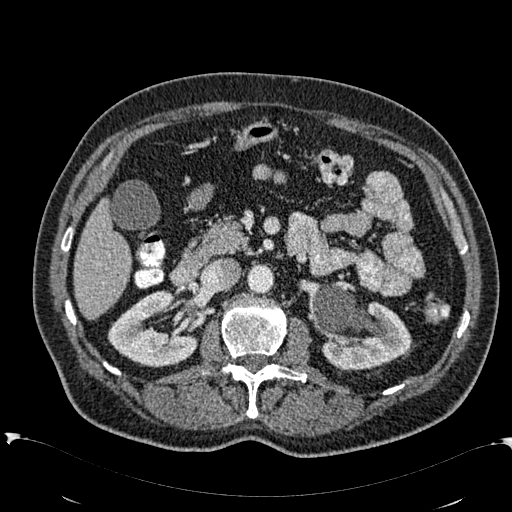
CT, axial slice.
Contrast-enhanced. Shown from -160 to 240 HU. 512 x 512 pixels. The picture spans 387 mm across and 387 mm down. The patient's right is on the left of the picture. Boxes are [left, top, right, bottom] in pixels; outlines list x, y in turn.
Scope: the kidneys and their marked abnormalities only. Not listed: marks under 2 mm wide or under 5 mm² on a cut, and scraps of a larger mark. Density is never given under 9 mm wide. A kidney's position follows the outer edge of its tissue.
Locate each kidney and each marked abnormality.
Right kidney tissue: outline [155, 292, 169, 293, 174, 301, 166, 310, 144, 320, 140, 324, 140, 328, 142, 330, 151, 328, 154, 331, 160, 333, 162, 343, 165, 346, 166, 346, 173, 337, 193, 336, 197, 339, 196, 349, 186, 359, 172, 365, 151, 366, 134, 361, 123, 355, 111, 345, 108, 338, 108, 332, 111, 325, 122, 314, 142, 298], cut through its mid portion. Left kidney tissue: outline [370, 303, 381, 304, 400, 318, 409, 332, 409, 350, 404, 355, 394, 360, 391, 360, 388, 363, 375, 366, 374, 368, 348, 370, 337, 368, 325, 358, 323, 352, 323, 345, 325, 343, 332, 341, 346, 348, 354, 347, 356, 345, 359, 345, 362, 340, 371, 339, 373, 337, 381, 337, 385, 334, 385, 329, 377, 319, 370, 315, 368, 311], at the level of its mid portion.
No lesion is recorded in either kidney on this cut.